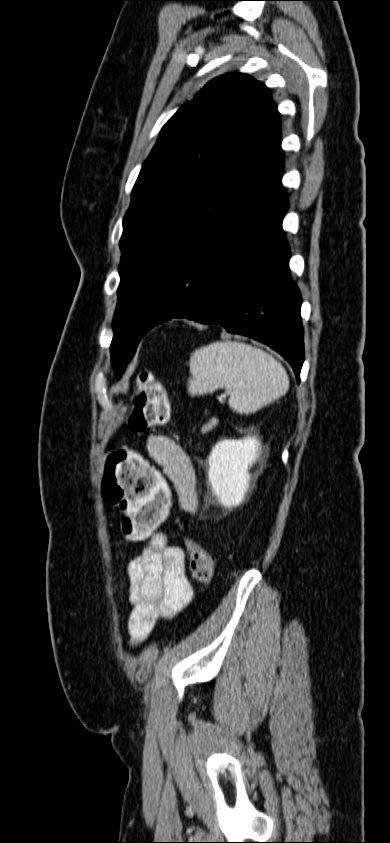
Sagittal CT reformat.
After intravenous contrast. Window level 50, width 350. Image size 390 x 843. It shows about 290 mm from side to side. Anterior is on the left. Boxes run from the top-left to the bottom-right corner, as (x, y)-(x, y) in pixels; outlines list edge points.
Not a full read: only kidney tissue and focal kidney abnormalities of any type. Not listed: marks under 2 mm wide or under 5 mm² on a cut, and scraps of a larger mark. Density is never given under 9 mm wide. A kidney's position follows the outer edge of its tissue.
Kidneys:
Left kidney tissue: outline (246, 437) (258, 438) (260, 449) (249, 467) (249, 486) (246, 491) (244, 501) (239, 506) (231, 510) (227, 510) (218, 502) (211, 489) (209, 474) (210, 454) (216, 445) (227, 439) (243, 439).
No focal lesion is recorded in the left kidney on this cut.